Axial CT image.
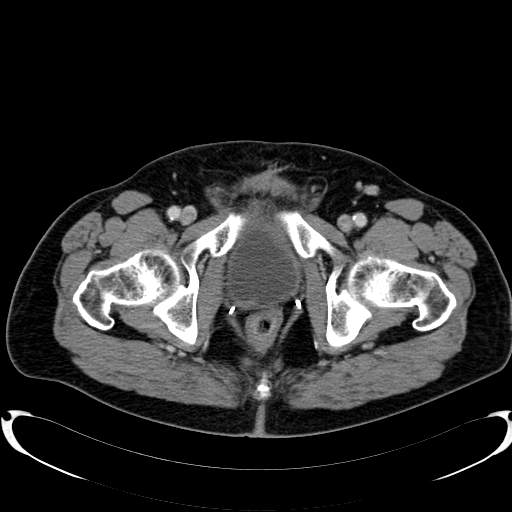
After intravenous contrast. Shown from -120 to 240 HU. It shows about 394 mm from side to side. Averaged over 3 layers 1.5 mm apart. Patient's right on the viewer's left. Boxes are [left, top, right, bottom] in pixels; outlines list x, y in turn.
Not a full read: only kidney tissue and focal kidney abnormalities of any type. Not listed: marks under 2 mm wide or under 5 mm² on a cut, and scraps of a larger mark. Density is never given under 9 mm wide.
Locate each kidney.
The slice lies below the level of the kidneys, by about 19 cm; no kidney tissue is cut.
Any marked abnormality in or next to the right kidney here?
No.
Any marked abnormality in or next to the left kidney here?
No.